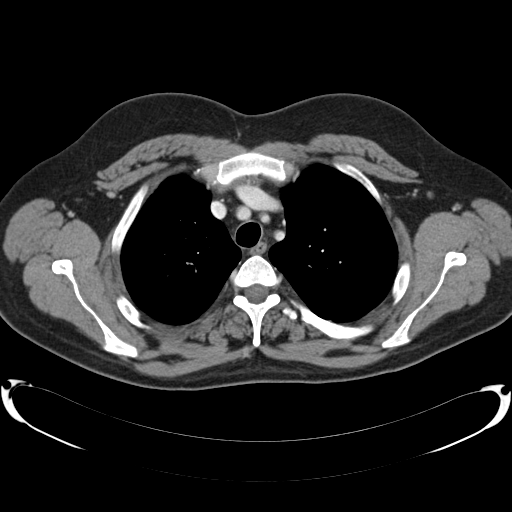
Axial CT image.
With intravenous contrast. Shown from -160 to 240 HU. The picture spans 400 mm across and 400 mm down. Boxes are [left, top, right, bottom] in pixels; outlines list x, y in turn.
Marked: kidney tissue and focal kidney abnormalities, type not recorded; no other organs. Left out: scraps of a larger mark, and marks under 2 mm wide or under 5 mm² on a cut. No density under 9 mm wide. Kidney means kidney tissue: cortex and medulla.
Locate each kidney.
This slice is about 23 cm above the level of the kidneys and shows no kidney.
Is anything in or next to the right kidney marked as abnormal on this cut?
No.
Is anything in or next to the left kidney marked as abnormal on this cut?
No.